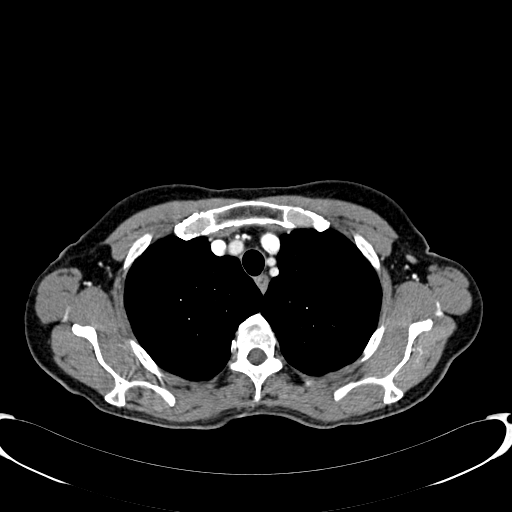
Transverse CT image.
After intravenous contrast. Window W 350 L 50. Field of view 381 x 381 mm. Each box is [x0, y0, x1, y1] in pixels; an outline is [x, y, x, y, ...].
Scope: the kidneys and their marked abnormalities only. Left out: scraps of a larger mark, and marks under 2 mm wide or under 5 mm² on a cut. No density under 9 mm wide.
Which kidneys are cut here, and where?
No kidney is on this slice, which lies roughly 24 cm above the level of the kidneys.
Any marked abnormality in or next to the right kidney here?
No.
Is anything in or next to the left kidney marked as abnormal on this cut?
No.